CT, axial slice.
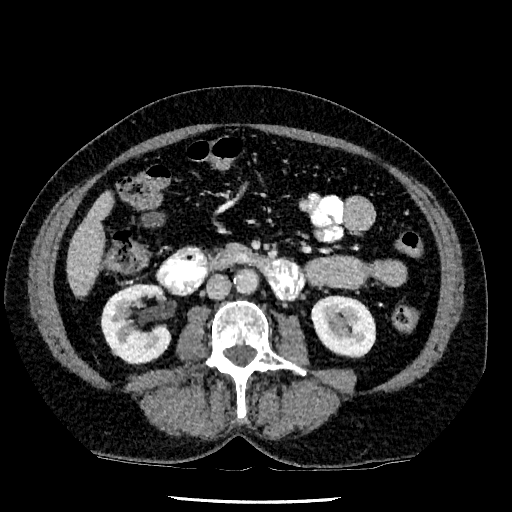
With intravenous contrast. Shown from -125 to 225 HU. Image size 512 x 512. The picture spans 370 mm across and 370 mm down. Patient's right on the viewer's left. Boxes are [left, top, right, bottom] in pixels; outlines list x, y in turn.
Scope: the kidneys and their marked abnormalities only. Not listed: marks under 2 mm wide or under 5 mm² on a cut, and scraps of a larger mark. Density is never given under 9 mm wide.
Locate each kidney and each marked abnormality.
Right kidney [99, 283, 171, 365], cut through its interpolar region. Left kidney [310, 294, 377, 358]; the slice crosses its lower pole.
No focal abnormality is marked in either kidney on this image.